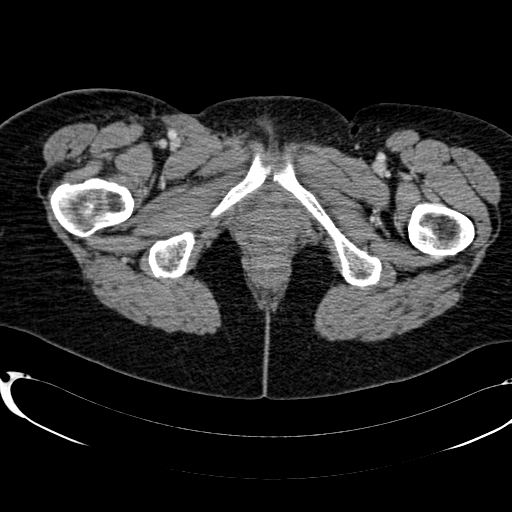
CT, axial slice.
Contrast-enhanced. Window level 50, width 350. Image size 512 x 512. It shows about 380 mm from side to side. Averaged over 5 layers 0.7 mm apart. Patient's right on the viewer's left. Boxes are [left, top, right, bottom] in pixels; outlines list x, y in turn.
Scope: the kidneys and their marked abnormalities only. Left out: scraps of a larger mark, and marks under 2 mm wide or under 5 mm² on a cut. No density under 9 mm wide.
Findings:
This slice is about 18 cm below the level of the kidneys and shows no kidney.